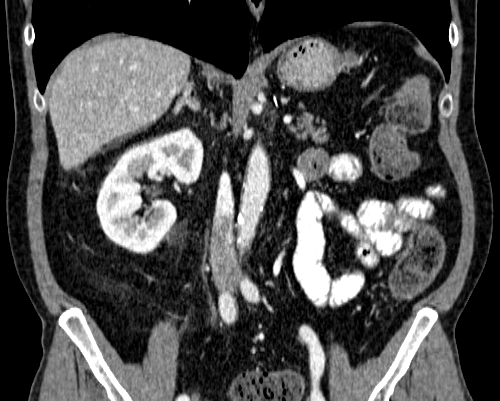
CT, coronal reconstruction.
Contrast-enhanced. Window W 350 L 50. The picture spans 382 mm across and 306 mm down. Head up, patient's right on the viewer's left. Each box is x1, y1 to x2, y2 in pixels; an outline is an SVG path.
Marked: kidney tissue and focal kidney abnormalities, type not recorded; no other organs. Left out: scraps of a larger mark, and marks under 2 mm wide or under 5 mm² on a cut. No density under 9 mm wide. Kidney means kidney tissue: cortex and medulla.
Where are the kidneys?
Right kidney tissue: x1=95 y1=129 x2=206 y2=255. The left kidney is absent.
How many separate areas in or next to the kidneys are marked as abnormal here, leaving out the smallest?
None to list on this cut.